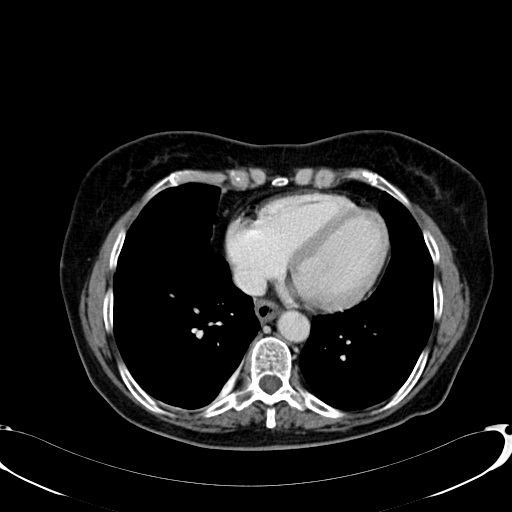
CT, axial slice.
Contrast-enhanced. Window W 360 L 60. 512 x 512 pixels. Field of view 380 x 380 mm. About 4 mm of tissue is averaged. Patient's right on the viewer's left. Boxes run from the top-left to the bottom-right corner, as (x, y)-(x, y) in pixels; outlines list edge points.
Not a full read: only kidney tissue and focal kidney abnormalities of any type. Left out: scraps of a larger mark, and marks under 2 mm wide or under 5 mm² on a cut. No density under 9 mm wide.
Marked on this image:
The slice lies above the level of the kidneys, by about 8 cm; no kidney tissue is cut.